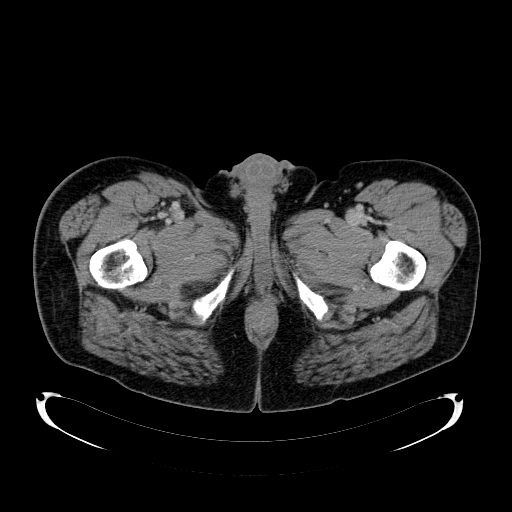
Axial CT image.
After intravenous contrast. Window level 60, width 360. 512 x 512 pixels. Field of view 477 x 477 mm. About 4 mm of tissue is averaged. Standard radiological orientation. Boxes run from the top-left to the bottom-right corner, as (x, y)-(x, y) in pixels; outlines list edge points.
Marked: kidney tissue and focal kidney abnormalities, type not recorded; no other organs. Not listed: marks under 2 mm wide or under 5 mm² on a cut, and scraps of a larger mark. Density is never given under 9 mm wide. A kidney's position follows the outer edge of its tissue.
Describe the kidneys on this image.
No kidney is on this slice, which lies about 27 cm below the level of the kidneys.